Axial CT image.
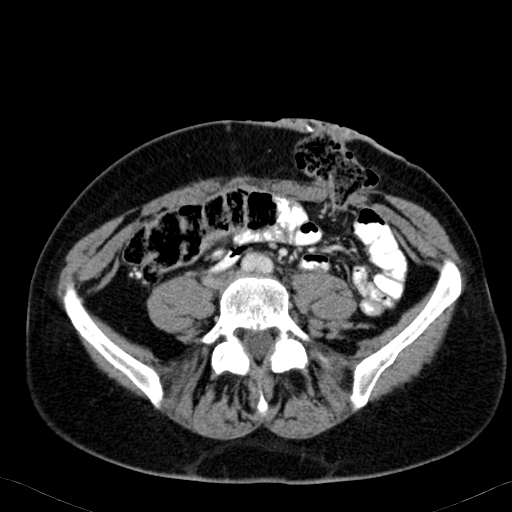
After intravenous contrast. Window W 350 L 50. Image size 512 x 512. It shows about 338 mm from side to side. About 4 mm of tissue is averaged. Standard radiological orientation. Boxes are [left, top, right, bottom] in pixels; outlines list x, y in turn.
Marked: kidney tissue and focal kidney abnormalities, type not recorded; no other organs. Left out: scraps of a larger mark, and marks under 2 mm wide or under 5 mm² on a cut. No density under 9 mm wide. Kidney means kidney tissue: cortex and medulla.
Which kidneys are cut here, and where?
The slice lies below the level of the kidneys, by roughly 3 cm; no kidney tissue is cut.
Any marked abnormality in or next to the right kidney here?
No.
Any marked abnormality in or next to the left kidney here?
No.